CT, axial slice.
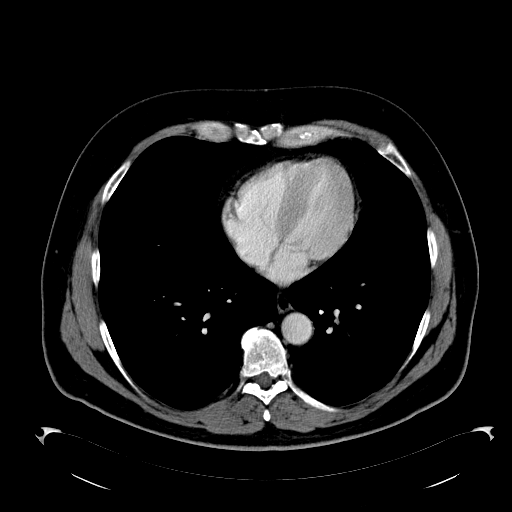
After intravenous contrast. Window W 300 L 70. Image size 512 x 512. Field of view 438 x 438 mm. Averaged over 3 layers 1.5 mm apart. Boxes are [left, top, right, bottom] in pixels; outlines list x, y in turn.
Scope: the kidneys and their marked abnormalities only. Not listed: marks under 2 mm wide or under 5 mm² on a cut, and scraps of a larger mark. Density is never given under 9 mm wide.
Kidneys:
The slice lies above the level of the kidneys, by roughly 10 cm; no kidney tissue is cut.